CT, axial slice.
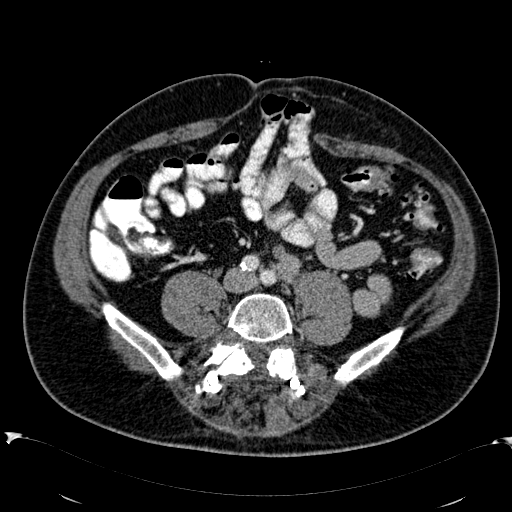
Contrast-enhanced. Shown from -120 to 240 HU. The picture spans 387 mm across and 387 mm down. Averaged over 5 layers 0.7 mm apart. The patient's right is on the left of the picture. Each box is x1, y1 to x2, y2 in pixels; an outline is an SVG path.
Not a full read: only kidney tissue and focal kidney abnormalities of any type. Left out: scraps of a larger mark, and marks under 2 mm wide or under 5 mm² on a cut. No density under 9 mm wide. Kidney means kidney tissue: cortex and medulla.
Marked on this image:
The slice lies below the level of the kidneys, by roughly 4 cm; no kidney tissue is cut.